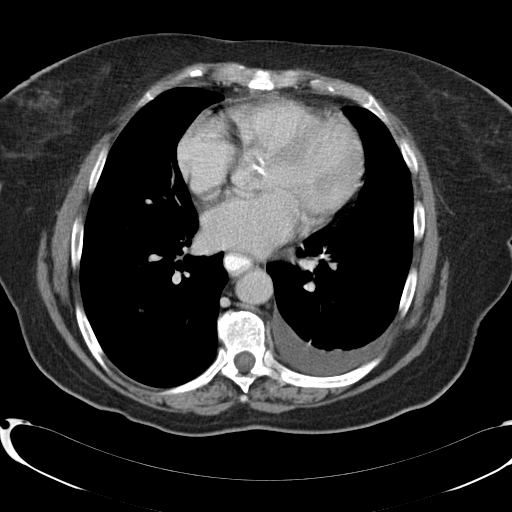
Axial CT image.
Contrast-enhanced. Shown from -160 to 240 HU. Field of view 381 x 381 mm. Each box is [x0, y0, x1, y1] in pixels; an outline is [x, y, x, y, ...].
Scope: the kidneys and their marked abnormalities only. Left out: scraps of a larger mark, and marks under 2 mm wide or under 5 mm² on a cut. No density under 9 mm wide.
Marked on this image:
The slice lies above the level of the kidneys, by roughly 9 cm; no kidney tissue is cut.